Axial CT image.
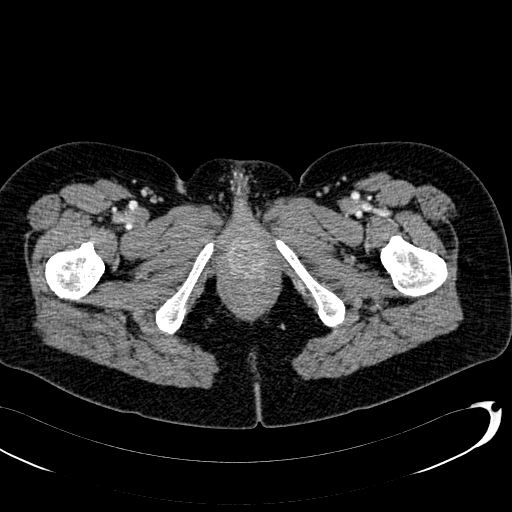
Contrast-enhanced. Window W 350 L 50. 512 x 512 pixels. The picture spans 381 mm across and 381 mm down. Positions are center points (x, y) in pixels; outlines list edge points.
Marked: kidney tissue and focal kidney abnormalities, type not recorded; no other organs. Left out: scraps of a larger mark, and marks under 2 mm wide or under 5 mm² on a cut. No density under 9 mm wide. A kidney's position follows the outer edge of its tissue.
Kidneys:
No kidney is on this slice, which lies roughly 20 cm below the level of the kidneys.